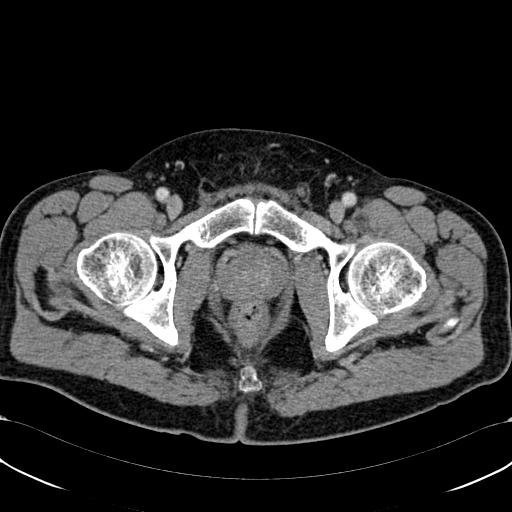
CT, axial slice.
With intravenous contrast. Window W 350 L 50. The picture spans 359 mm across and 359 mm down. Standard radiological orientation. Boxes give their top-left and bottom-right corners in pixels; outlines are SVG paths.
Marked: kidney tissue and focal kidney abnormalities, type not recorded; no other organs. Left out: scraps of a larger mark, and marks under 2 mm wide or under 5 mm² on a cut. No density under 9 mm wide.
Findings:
The slice lies below the level of the kidneys, by roughly 17 cm; no kidney tissue is cut.